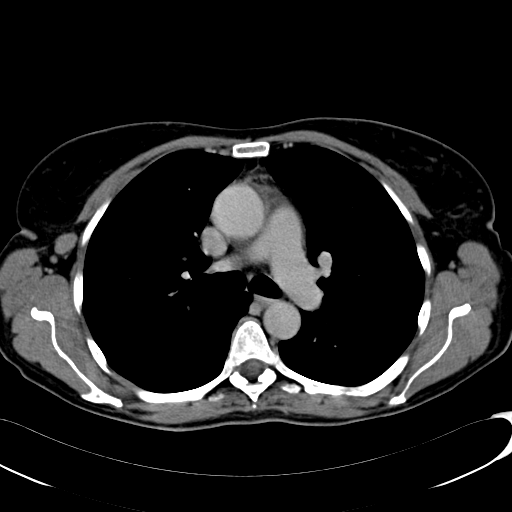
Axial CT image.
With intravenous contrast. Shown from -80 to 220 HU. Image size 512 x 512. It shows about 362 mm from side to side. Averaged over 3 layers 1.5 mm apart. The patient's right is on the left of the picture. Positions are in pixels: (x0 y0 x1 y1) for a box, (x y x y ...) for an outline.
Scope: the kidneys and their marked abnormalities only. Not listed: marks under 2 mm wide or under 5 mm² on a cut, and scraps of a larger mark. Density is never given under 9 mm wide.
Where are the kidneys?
The slice lies above the level of the kidneys, by about 13 cm; no kidney tissue is cut.
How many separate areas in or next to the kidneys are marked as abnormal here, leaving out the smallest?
None.